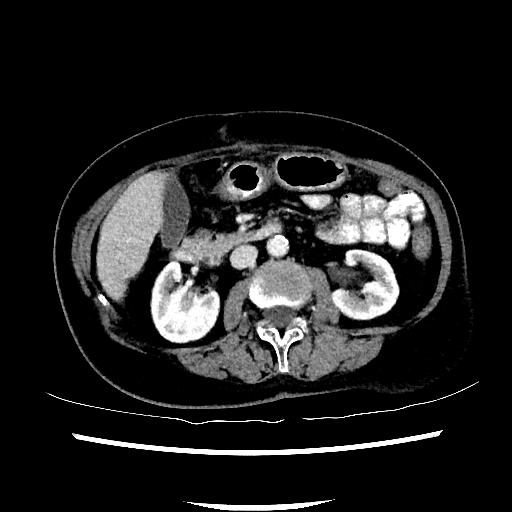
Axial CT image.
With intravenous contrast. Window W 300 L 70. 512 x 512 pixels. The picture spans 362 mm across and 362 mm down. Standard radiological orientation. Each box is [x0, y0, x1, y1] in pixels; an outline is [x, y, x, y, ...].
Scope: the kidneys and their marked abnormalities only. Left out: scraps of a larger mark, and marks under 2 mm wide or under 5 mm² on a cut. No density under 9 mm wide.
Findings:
Right kidney [150, 260, 222, 345], cut through its interpolar region. The left renal parenchyma is at [330, 248, 402, 321]; the slice crosses its interpolar region.
No focal lesion is recorded in either kidney on this cut.